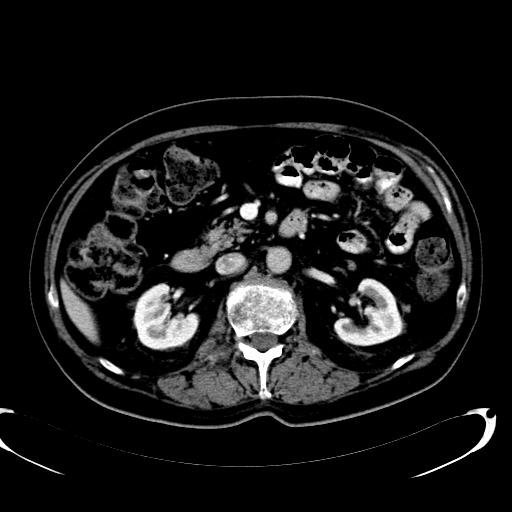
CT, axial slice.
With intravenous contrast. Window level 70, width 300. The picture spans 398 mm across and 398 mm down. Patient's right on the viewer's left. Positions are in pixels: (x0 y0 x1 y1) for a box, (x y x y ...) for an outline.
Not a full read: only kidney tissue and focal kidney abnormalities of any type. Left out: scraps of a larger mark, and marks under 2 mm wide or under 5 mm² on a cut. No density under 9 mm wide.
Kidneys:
The right renal parenchyma is at (132 282 202 352); the slice crosses its mid portion. Left kidney tissue: (332 277 404 348), at the level of its mid portion.
No focal lesion is recorded in either kidney on this cut.